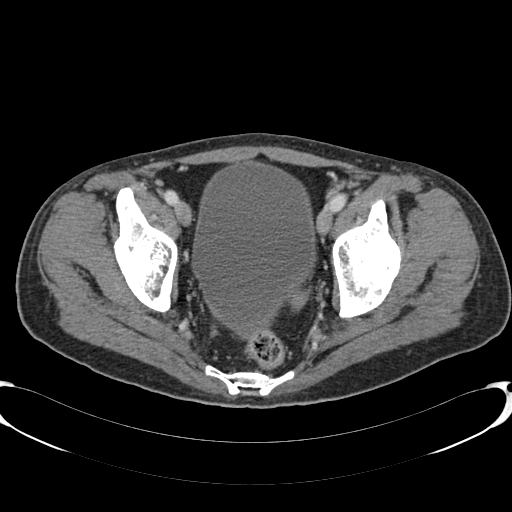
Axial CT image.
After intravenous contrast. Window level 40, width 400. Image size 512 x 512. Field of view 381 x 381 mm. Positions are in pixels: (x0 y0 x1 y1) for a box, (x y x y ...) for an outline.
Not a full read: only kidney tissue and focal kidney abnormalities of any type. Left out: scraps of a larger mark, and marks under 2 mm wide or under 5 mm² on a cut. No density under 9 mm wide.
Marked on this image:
No kidney is on this slice, which lies roughly 16 cm below the level of the kidneys.